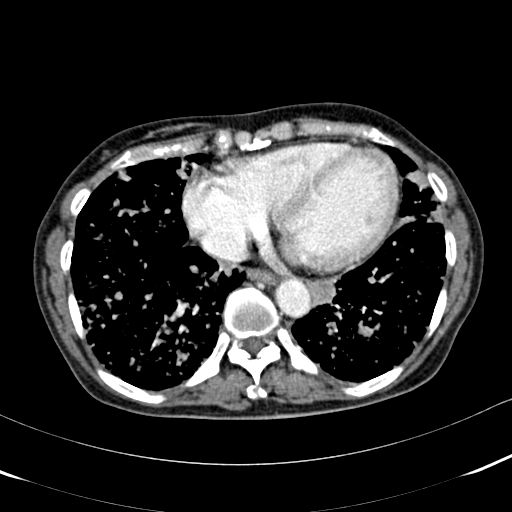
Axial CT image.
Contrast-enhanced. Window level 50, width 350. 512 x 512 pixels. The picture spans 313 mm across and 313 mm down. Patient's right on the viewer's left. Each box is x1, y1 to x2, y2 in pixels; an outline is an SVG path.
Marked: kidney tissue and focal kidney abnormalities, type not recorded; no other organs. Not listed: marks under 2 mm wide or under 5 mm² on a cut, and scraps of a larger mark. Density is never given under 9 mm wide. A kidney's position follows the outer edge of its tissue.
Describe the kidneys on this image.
The slice lies above the level of the kidneys, by roughly 5 cm; no kidney tissue is cut.